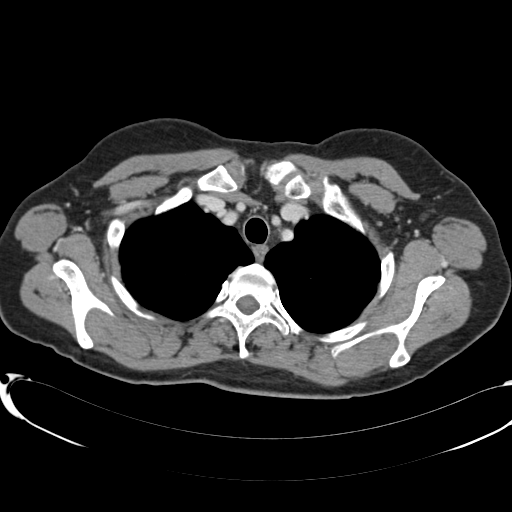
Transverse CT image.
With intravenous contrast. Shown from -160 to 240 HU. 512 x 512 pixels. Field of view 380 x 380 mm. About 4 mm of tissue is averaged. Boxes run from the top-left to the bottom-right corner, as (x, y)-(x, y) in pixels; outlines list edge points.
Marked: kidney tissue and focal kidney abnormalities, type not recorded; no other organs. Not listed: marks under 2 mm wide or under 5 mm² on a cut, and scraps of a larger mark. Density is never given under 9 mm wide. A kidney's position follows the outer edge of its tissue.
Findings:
This slice is about 26 cm above the level of the kidneys and shows no kidney.